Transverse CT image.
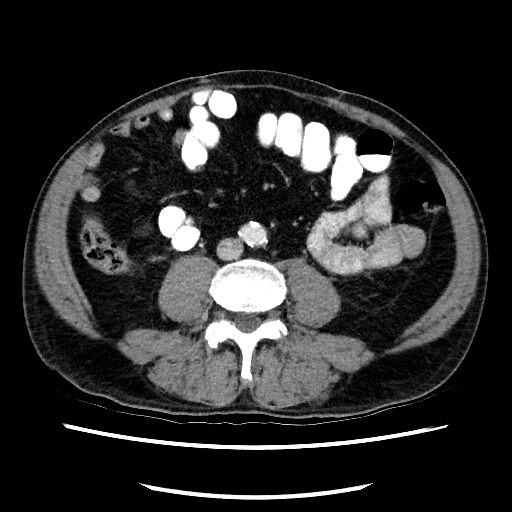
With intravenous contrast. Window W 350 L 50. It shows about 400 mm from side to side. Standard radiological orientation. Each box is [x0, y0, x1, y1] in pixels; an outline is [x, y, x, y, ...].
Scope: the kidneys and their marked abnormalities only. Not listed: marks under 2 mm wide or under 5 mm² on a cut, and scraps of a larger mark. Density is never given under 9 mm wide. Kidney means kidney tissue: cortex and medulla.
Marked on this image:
This slice is less than 3 cm below the level of the kidneys and shows no kidney.